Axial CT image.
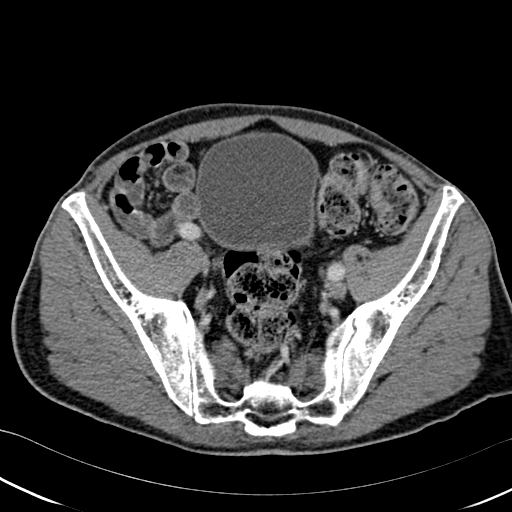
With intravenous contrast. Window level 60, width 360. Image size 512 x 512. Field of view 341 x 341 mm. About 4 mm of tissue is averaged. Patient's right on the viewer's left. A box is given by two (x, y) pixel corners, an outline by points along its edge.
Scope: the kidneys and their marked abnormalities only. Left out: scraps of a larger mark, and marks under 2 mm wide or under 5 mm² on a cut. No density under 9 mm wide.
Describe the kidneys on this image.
This slice is roughly 11 cm below the level of the kidneys and shows no kidney.